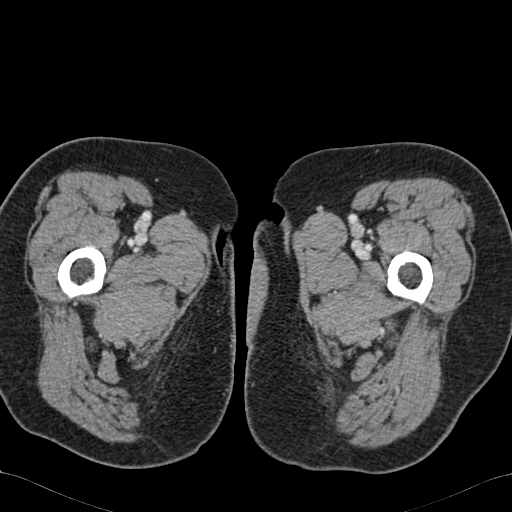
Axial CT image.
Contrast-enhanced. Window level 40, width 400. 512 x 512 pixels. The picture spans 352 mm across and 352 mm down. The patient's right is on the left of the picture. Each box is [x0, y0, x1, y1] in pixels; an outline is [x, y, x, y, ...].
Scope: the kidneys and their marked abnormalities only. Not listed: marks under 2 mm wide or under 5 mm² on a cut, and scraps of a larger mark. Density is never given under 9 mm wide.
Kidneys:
No kidney is on this slice, which lies about 24 cm below the level of the kidney.